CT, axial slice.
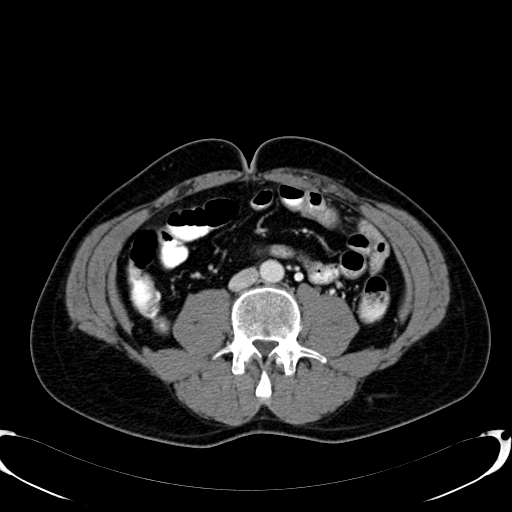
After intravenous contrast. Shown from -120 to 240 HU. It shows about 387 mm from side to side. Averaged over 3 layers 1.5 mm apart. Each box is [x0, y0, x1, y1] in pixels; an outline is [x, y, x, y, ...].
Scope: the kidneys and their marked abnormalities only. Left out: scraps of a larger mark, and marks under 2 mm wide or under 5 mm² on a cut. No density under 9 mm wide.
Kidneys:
The slice lies below the level of the kidney, by roughly 5 cm; no kidney tissue is cut.